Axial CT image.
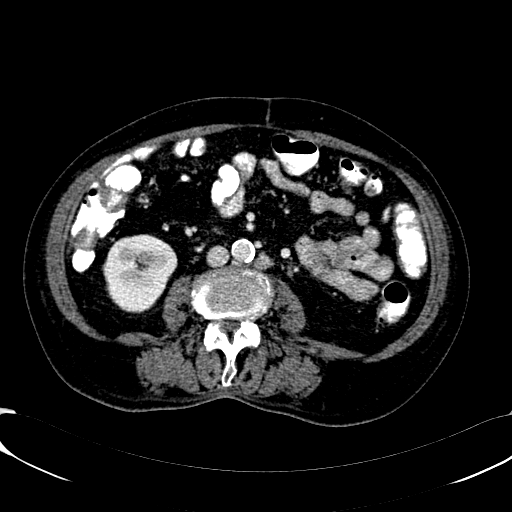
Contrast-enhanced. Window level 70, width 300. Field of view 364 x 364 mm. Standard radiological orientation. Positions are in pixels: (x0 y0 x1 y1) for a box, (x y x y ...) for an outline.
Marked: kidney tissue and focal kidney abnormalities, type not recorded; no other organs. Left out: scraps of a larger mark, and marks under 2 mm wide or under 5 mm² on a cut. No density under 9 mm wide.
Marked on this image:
The right renal parenchyma is at (103 233 179 313), cut through its lower pole. The left kidney is not seen on this cut.
No focal abnormality is recorded in the right kidney on this cut.